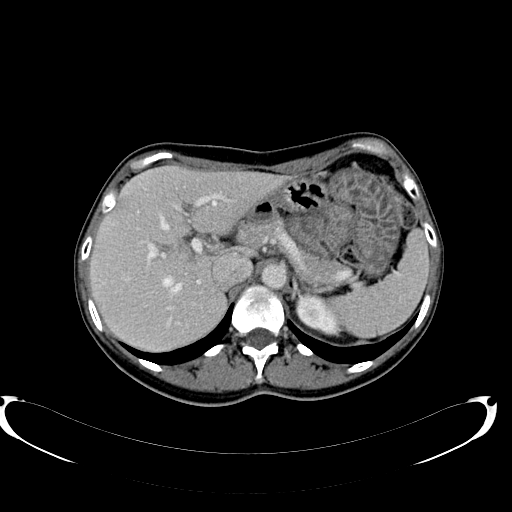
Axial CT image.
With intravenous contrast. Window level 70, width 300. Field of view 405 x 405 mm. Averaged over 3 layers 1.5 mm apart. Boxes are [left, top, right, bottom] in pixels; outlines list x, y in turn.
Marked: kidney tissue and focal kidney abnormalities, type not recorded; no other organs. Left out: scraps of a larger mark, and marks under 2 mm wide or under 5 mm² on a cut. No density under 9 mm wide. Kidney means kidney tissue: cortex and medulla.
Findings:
No right kidney on this image. Left kidney tissue: [296, 295, 339, 336], at the level of its upper pole.
The left kidney shows no marked focal lesion here.